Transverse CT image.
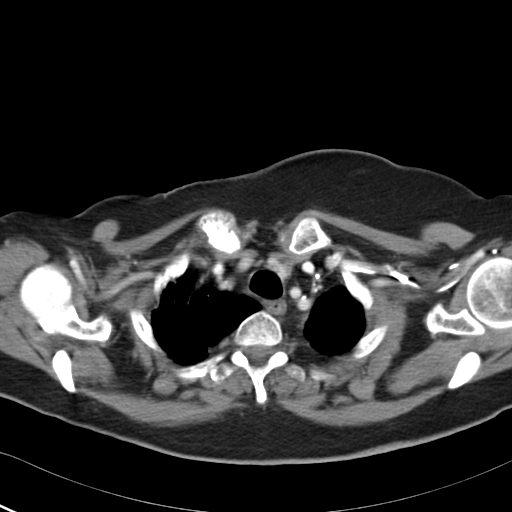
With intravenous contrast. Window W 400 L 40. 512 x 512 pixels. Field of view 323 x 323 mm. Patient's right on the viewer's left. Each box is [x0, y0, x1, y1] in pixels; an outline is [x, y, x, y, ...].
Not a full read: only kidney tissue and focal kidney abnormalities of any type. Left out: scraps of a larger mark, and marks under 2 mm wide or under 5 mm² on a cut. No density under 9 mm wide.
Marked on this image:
No kidney is on this slice, which lies roughly 24 cm above the level of the kidneys.